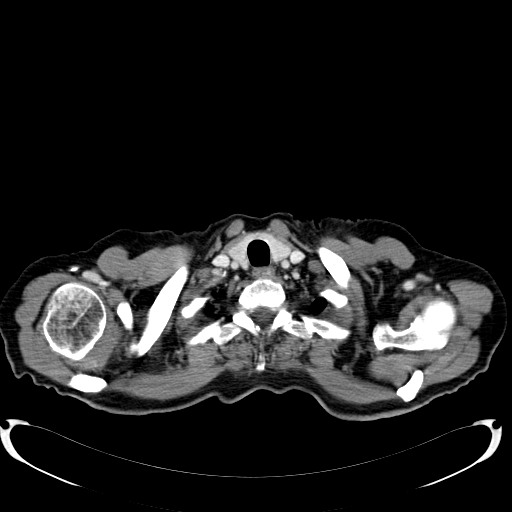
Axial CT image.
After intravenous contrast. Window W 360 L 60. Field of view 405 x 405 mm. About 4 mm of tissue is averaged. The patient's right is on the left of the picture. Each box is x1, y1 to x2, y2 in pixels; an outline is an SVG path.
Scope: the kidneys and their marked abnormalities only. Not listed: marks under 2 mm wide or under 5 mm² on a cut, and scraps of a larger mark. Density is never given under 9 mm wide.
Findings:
No kidney is on this slice, which lies roughly 29 cm above the level of the kidney.